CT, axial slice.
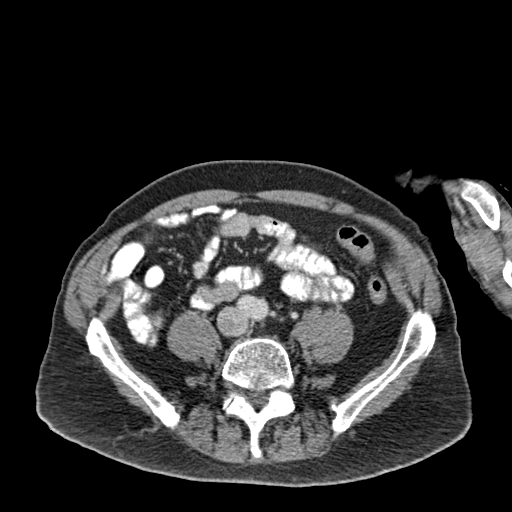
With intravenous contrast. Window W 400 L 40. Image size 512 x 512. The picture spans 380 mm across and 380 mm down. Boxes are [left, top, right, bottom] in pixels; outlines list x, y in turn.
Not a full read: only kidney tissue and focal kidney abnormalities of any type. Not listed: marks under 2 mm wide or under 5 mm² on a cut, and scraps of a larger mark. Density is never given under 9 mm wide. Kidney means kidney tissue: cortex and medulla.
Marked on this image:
This slice is less than 3 cm below the level of the kidney and shows no kidney.